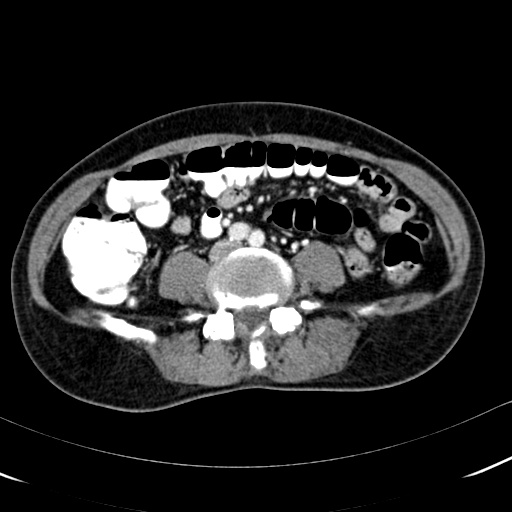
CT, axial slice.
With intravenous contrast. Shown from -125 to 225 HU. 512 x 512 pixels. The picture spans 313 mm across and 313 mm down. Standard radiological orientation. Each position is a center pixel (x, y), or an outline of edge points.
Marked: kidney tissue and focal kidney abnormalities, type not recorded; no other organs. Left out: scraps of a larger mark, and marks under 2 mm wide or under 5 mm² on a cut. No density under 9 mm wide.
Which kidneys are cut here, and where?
The slice lies below the level of the kidneys, by roughly 4 cm; no kidney tissue is cut.
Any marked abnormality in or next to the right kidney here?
No.
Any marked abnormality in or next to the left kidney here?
No.